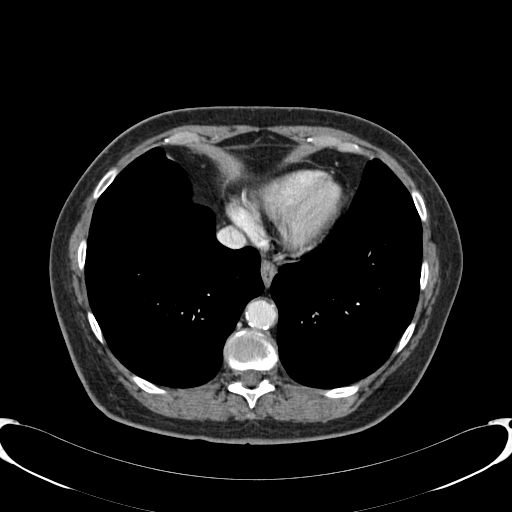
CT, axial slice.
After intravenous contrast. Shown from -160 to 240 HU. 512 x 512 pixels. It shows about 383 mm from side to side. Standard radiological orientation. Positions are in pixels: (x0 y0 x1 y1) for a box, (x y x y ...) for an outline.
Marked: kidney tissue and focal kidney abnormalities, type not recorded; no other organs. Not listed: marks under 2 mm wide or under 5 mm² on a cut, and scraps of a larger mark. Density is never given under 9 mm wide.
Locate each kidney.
No kidney is on this slice, which lies roughly 6 cm above the level of the kidneys.
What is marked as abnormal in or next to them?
None.